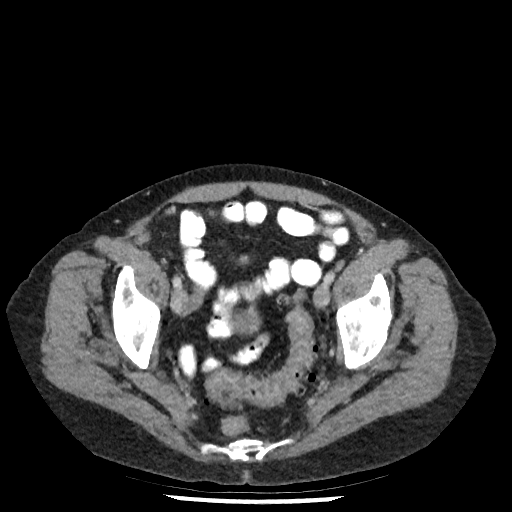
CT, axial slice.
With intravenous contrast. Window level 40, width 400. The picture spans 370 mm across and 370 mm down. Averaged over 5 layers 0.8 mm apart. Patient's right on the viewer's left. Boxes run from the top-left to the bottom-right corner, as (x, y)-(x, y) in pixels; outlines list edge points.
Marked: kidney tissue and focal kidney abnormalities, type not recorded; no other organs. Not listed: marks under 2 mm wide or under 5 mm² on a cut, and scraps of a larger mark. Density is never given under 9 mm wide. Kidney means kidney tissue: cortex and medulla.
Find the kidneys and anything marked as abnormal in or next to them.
No kidney is on this slice, which lies about 11 cm below the level of the kidneys.